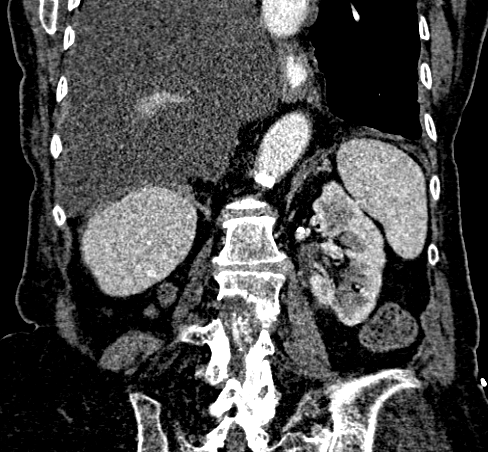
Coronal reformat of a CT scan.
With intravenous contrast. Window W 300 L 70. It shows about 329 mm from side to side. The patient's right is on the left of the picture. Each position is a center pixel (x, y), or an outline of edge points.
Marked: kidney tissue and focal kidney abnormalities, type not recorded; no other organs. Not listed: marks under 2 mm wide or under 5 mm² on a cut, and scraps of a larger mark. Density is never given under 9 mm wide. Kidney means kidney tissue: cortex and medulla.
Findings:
The right renal fossa holds no kidney. Left kidney tissue: outline (329, 184) (340, 186) (349, 197) (359, 205) (361, 211) (366, 217) (371, 220) (372, 224) (380, 233) (383, 242) (384, 265) (383, 275) (381, 278) (381, 288) (371, 314) (366, 318) (361, 325) (355, 325) (353, 327) (349, 327) (342, 323) (335, 312) (330, 307) (322, 303) (311, 290) (311, 279) (314, 273) (322, 277) (328, 278) (332, 282) (332, 284) (338, 288) (344, 287) (347, 291) (352, 291) (355, 293) (357, 291) (357, 284) (349, 275) (350, 260) (346, 254) (346, 248) (336, 238) (332, 241) (329, 240) (328, 236) (319, 226) (319, 222) (316, 219) (316, 214) (313, 209) (316, 200) (324, 191) (325, 186).
- Lesion of the left kidney, at center (340, 303); seen only at its margin on this cut.